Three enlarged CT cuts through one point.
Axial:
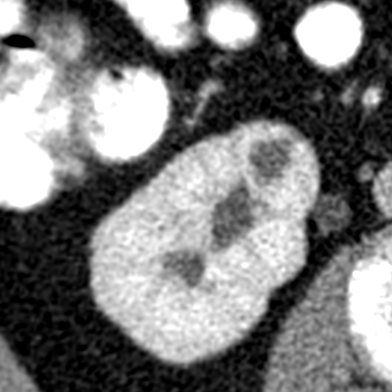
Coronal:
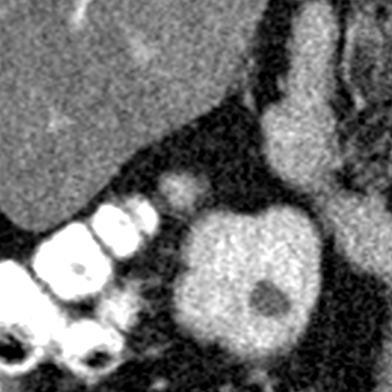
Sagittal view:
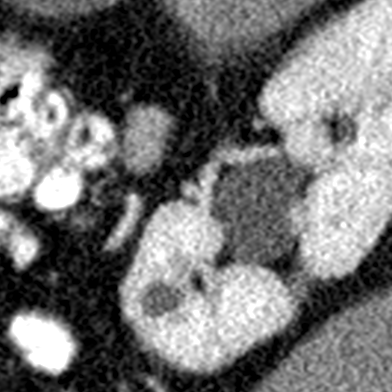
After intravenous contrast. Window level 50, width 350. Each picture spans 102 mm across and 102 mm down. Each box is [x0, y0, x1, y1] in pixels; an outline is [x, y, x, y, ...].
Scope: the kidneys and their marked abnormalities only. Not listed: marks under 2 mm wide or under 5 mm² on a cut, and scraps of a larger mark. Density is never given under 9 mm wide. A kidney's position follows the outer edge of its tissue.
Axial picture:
Right kidney tissue: [89, 120, 321, 367]; the slice crosses its lower third.
- Abnormality of the right kidney, anteromedial part, 12 x 10 mm, at [248, 137, 292, 182]; about 15 HU inside, near water density.
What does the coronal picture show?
Right kidney tissue: [174, 204, 325, 361].
- 11 x 9 mm abnormality of the right kidney, at [248, 279, 293, 320].
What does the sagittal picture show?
Right kidney tissue: in two parts, outline [174, 202, 208, 206, 219, 233, 218, 241, 208, 249, 201, 259, 199, 264, 201, 270, 190, 279, 189, 288, 193, 293, 199, 293, 208, 285, 213, 270, 227, 267, 250, 267, 270, 270, 290, 294, 290, 313, 274, 333, 256, 340, 246, 349, 222, 360, 210, 371, 183, 371, 154, 355, 140, 340, 124, 310, 124, 284, 137, 260, 142, 238, 158, 211] and outline [366, 0, 391, 0, 391, 213, 380, 234, 354, 267, 341, 275, 320, 276, 314, 274, 308, 267, 301, 230, 304, 209, 316, 184, 316, 175, 312, 167, 272, 122, 268, 111, 266, 90, 286, 63, 313, 35] (partly outside the picture).
Abnormality of the right kidney, anterior lower third, 10 x 9 mm, at [139, 280, 182, 319].
The abnormality at [248, 137, 292, 182] (axial), [248, 279, 293, 320] (coronal) and [139, 280, 182, 319] (sagittal) is one and the same: right kidney, anteromedial lower third, 11 mm wide, 11 mm deep and 10 mm tall on these cuts.